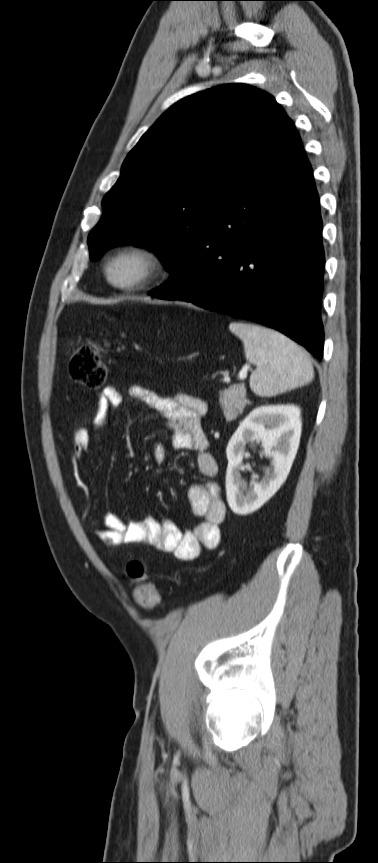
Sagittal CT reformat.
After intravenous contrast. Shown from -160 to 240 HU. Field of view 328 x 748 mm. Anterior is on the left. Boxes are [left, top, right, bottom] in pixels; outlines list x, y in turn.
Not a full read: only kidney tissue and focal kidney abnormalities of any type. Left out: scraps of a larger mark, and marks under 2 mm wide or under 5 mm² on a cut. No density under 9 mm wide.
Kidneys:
Left kidney [224, 402, 304, 517].
The left kidney shows no marked lesion here.